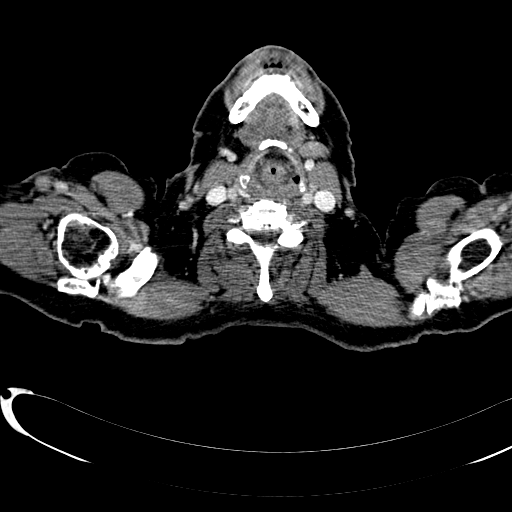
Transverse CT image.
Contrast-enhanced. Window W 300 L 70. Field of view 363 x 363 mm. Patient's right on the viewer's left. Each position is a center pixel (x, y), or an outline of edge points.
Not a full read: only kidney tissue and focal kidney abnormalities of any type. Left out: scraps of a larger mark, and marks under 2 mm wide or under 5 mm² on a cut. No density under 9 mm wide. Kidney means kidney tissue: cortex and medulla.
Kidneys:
This slice is about 28 cm above the level of the kidneys and shows no kidney.